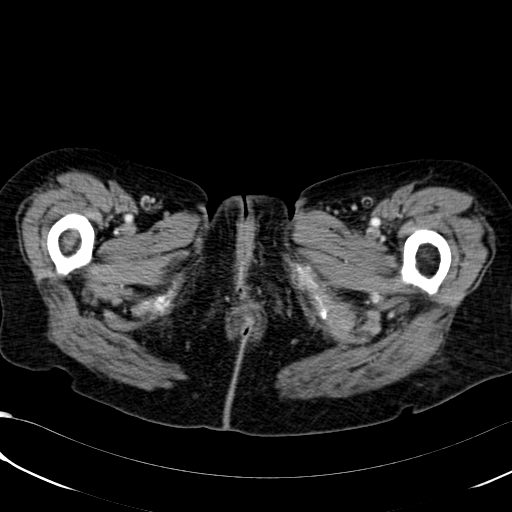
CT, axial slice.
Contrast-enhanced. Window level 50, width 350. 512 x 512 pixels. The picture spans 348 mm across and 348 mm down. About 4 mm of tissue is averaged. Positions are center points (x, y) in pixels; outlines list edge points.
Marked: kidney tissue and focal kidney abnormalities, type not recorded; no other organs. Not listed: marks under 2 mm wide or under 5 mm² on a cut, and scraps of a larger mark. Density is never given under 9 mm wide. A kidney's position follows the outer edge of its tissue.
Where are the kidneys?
No kidney is on this slice, which lies about 22 cm below the level of the kidneys.
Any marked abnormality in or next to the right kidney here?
No.
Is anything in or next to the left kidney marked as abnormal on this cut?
No.